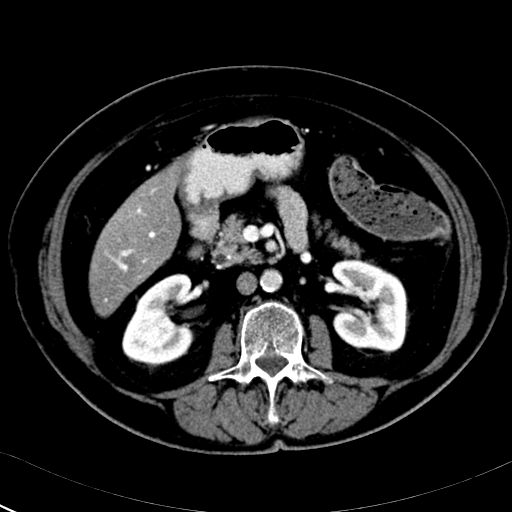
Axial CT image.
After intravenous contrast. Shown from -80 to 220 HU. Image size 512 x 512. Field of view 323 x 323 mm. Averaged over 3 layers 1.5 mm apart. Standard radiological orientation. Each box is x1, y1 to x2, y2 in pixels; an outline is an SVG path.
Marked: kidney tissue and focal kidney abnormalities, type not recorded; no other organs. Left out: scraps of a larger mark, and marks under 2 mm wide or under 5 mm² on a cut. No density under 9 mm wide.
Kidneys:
The right renal parenchyma is at x1=120 y1=272 x2=198 y2=365, at the level of its mid portion. Left kidney x1=331 y1=259 x2=408 y2=352, cut through its mid portion.
No focal lesion is recorded in either kidney on this cut.